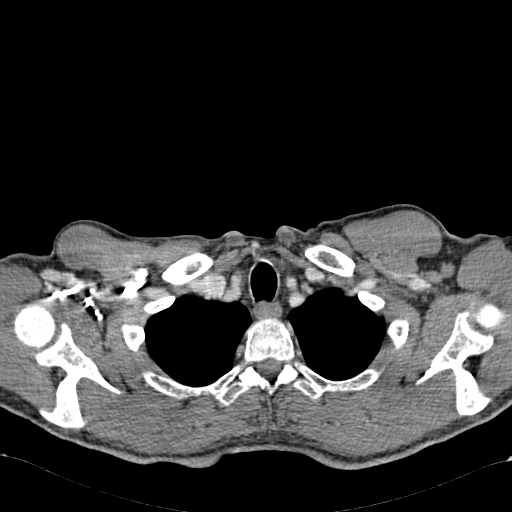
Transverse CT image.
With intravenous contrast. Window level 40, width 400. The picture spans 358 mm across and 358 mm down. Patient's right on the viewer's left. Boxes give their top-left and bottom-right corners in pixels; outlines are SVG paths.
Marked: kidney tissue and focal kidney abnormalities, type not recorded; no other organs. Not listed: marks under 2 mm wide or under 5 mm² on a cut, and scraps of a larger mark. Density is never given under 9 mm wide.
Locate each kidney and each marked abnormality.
The slice lies above the level of the kidney, by about 25 cm; no kidney tissue is cut.